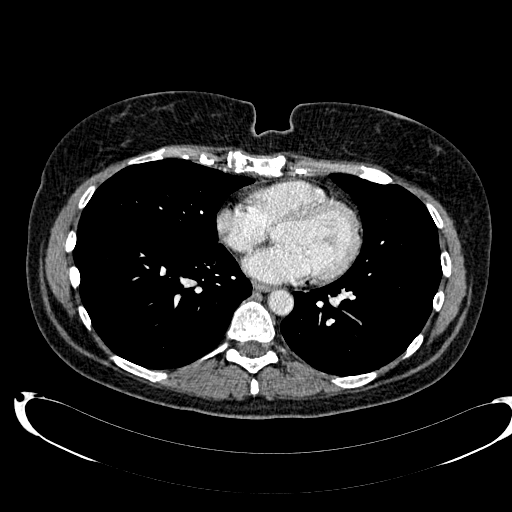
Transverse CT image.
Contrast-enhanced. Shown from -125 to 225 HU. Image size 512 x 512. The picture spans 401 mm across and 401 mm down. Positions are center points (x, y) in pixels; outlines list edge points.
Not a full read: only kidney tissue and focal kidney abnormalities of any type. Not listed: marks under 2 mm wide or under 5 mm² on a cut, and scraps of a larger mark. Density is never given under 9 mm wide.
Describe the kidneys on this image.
The slice lies above the level of the kidneys, by about 11 cm; no kidney tissue is cut.